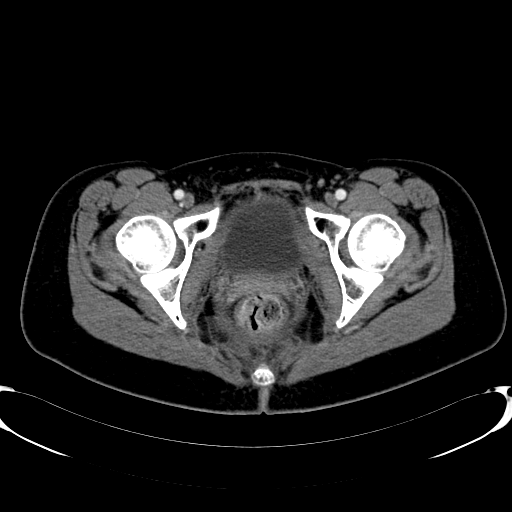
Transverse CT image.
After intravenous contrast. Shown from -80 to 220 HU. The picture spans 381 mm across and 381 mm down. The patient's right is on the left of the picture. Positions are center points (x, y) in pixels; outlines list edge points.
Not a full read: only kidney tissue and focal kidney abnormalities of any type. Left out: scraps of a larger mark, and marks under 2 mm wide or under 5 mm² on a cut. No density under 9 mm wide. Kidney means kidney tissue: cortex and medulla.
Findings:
No kidney is on this slice, which lies roughly 16 cm below the level of the kidneys.